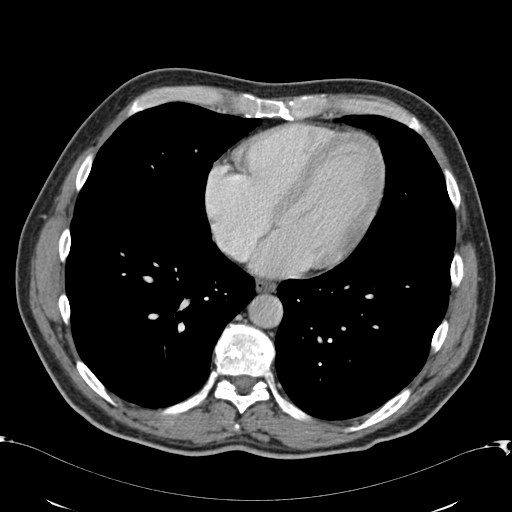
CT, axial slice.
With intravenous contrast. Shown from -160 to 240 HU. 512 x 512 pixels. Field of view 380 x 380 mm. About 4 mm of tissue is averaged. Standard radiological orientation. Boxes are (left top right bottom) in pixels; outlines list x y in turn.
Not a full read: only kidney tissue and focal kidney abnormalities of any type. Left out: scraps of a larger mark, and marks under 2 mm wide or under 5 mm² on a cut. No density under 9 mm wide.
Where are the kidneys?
This slice is about 6 cm above the level of the kidneys and shows no kidney.
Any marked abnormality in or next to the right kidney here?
No.
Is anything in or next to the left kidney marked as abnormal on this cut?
No.